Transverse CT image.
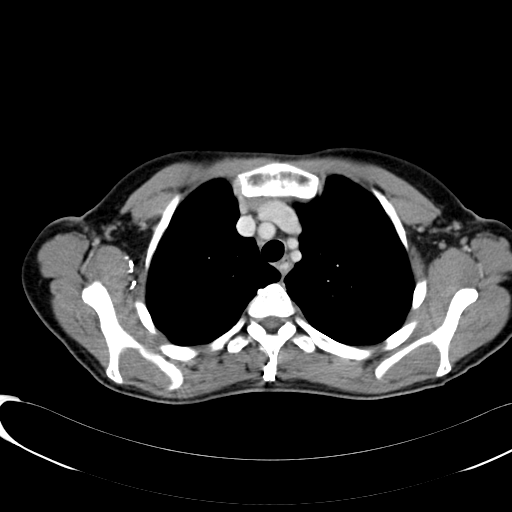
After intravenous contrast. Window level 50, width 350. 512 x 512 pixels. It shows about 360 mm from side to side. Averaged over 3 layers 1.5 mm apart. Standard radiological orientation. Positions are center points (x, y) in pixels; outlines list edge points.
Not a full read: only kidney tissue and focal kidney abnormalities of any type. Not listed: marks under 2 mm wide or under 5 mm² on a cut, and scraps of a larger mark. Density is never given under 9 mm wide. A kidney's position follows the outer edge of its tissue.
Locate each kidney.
This slice is about 20 cm above the level of the kidneys and shows no kidney.
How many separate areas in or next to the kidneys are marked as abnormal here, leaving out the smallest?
None.